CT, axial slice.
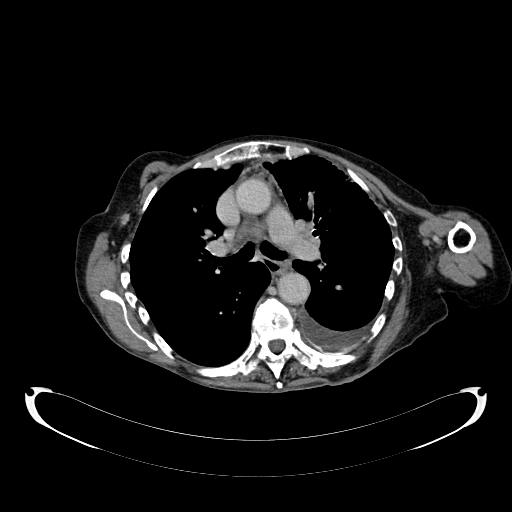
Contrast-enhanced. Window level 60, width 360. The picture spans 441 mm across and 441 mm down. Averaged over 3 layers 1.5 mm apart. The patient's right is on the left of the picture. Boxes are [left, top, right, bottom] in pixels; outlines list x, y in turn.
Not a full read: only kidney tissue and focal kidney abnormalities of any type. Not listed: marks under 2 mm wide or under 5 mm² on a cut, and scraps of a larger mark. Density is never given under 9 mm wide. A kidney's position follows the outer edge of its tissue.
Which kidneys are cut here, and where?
No kidney is on this slice, which lies about 13 cm above the level of the kidneys.
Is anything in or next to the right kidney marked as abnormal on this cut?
No.
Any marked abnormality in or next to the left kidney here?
No.